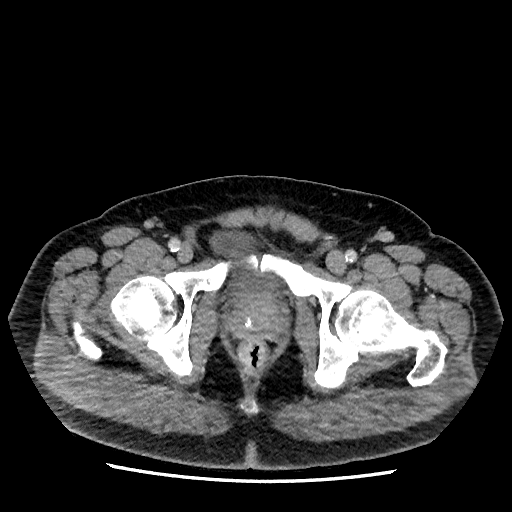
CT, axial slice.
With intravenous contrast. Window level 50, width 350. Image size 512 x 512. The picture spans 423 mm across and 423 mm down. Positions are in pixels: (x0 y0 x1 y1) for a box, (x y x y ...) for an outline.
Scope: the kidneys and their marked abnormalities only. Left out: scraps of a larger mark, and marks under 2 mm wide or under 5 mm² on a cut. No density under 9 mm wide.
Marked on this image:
The slice lies below the level of the kidneys, by about 15 cm; no kidney tissue is cut.